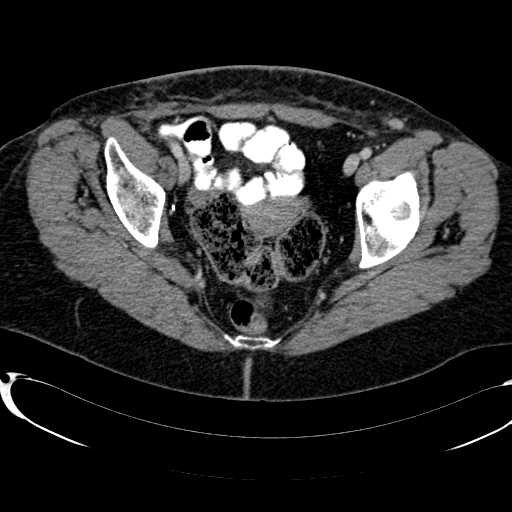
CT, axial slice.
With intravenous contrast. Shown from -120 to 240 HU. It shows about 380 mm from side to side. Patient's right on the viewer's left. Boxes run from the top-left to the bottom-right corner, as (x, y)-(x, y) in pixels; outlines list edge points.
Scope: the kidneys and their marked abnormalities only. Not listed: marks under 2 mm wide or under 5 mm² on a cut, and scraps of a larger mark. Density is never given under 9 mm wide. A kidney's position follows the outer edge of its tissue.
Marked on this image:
No kidney is on this slice, which lies roughly 11 cm below the level of the kidneys.